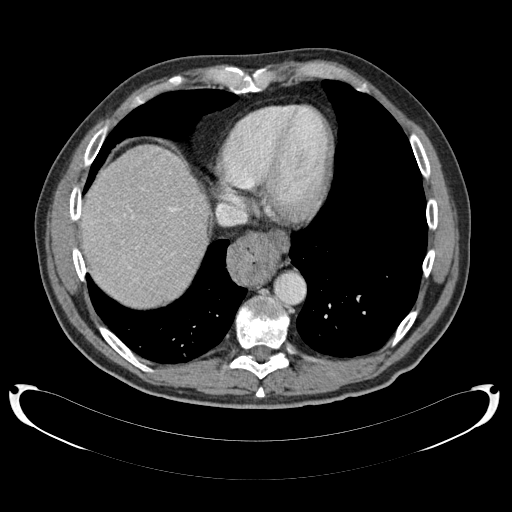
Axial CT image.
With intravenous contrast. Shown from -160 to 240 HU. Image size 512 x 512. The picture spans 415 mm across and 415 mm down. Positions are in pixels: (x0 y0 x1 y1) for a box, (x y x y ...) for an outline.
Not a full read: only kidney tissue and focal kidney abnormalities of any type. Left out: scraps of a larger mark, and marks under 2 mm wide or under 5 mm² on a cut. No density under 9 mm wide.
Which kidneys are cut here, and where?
The slice lies above the level of the kidneys, by about 7 cm; no kidney tissue is cut.
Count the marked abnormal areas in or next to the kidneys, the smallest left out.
None.